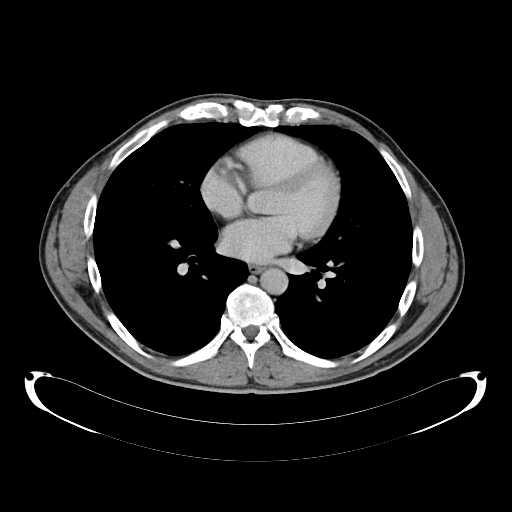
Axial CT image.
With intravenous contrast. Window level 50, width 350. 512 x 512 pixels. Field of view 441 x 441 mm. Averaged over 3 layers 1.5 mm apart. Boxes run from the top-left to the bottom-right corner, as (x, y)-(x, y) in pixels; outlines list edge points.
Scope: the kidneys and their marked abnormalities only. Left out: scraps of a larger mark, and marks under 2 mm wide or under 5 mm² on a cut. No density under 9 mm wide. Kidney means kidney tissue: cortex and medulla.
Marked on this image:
This slice is roughly 12 cm above the level of the kidneys and shows no kidney.